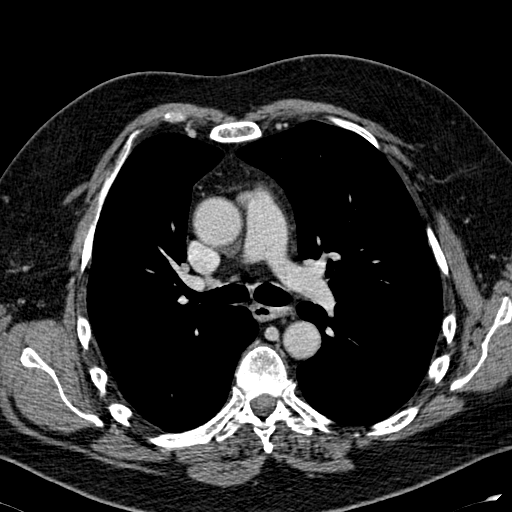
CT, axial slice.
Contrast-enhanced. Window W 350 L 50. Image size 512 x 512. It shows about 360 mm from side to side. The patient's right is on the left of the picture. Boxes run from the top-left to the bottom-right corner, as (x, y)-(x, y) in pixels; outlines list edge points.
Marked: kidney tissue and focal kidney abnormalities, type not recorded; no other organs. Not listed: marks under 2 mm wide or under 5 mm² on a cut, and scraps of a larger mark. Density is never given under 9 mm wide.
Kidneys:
No kidney is on this slice, which lies about 16 cm above the level of the kidneys.